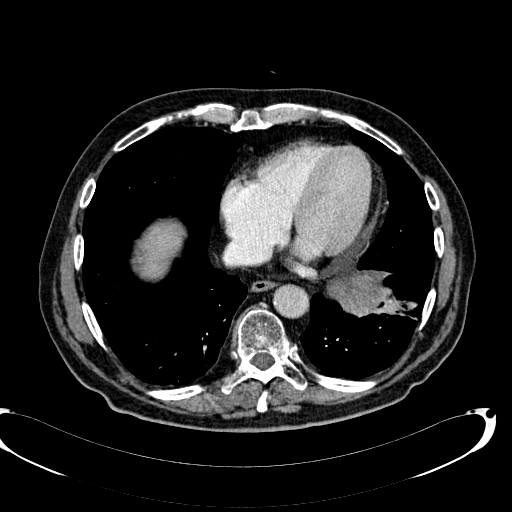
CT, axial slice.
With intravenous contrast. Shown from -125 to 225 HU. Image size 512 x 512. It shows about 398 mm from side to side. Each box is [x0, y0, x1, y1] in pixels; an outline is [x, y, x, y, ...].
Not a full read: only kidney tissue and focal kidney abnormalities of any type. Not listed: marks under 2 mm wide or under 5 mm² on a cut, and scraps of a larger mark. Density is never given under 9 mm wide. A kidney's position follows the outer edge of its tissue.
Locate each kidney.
This slice is about 8 cm above the level of the kidneys and shows no kidney.
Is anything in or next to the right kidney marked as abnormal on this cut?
No.
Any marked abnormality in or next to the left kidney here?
No.